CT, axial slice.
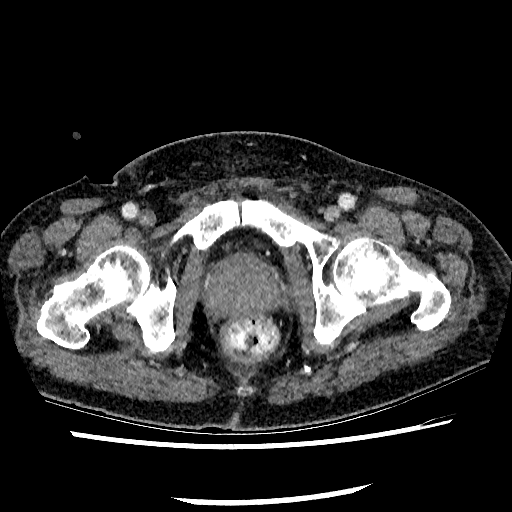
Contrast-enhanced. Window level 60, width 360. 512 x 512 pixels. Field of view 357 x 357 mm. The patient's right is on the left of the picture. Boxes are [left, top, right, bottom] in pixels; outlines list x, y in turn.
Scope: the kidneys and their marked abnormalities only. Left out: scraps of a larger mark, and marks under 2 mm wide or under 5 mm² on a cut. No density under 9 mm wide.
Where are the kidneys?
The slice lies below the level of the kidneys, by roughly 12 cm; no kidney tissue is cut.
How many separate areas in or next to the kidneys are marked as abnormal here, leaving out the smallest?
None.